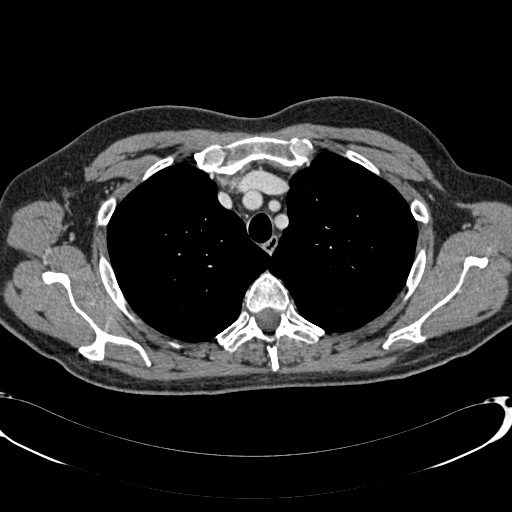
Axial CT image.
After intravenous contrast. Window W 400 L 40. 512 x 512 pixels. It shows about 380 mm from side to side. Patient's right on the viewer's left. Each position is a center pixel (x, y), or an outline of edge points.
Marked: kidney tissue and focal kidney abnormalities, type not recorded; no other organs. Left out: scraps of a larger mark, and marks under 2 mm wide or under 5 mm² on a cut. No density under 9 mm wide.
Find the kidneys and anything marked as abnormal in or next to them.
This slice is roughly 20 cm above the level of the kidneys and shows no kidney.